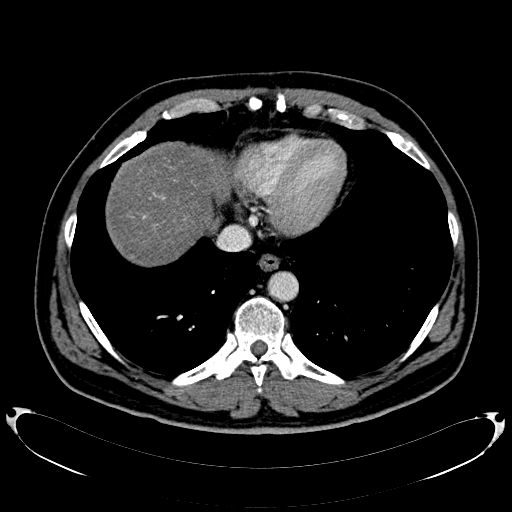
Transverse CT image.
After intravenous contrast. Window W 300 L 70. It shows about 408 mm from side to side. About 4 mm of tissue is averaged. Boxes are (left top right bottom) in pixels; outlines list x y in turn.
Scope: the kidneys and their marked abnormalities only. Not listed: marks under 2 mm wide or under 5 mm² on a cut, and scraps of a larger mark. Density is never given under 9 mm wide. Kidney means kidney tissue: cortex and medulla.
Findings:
This slice is about 10 cm above the level of the kidneys and shows no kidney.